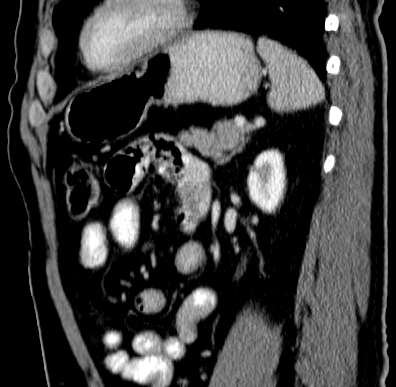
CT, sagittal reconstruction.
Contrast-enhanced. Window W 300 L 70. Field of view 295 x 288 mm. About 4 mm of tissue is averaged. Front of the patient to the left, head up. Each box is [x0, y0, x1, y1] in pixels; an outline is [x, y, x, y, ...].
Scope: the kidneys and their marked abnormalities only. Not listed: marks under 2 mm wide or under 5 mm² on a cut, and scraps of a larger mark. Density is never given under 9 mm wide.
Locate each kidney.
The left renal parenchyma is at [245, 149, 288, 216].
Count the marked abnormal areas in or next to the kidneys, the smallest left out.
None.
No abnormality is recorded in the left kidney on this cut.